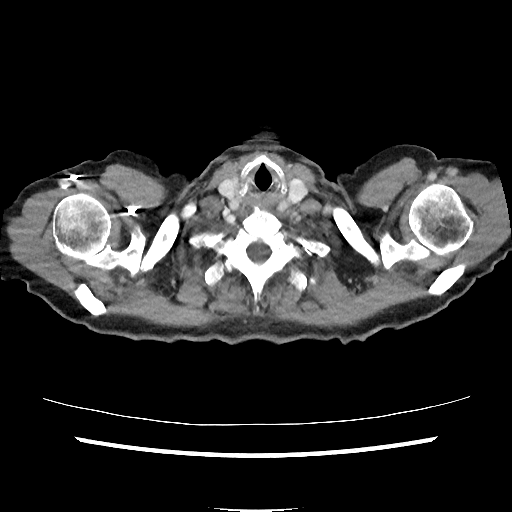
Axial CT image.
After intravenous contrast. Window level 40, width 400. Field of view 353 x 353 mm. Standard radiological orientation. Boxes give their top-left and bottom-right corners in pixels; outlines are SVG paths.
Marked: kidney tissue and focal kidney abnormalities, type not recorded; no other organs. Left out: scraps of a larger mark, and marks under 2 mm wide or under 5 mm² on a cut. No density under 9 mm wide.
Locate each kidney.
This slice is about 25 cm above the level of the kidneys and shows no kidney.
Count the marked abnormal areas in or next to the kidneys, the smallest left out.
None.